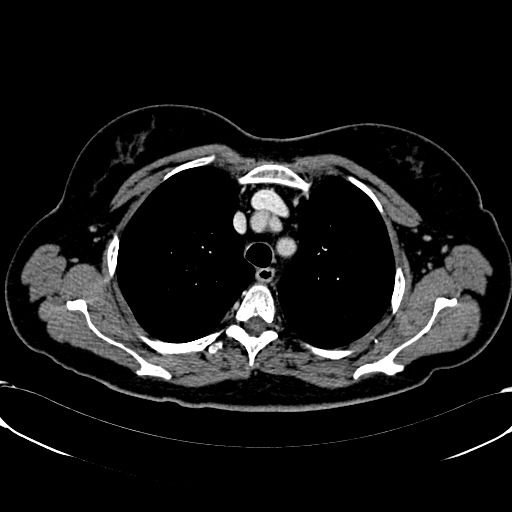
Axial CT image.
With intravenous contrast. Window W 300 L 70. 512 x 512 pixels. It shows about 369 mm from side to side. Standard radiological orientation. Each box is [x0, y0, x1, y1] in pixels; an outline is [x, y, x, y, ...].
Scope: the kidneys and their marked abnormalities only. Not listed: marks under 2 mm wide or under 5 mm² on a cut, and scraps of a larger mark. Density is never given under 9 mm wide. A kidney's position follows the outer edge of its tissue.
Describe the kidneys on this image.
The slice lies above the level of the kidneys, by roughly 19 cm; no kidney tissue is cut.